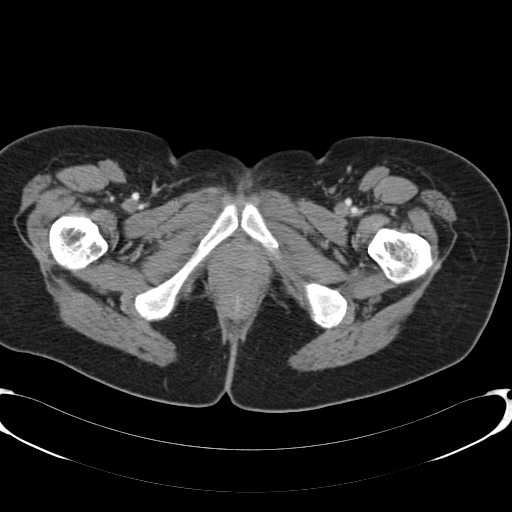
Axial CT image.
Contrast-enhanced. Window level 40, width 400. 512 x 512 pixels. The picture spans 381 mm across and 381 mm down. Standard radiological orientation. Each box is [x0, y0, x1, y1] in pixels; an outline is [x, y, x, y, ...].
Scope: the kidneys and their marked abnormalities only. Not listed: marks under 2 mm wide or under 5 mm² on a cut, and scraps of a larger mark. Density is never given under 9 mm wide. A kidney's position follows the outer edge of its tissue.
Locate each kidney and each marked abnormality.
The slice lies below the level of the kidneys, by about 21 cm; no kidney tissue is cut.